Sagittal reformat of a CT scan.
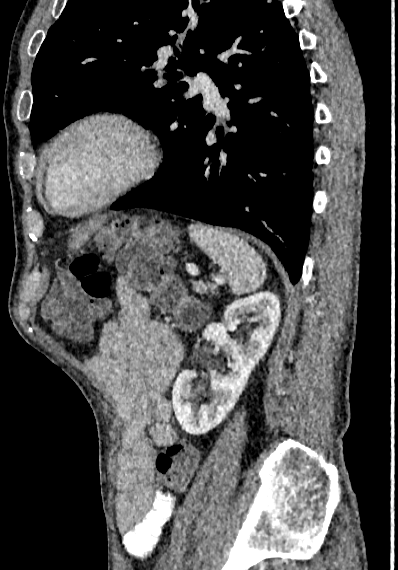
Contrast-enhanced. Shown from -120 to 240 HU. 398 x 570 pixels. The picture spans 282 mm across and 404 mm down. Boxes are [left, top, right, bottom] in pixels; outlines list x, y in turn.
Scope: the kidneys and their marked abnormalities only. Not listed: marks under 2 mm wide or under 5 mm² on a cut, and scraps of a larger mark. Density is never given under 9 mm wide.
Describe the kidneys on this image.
Left kidney [170, 290, 283, 438].
No abnormality is recorded in the left kidney on this cut.